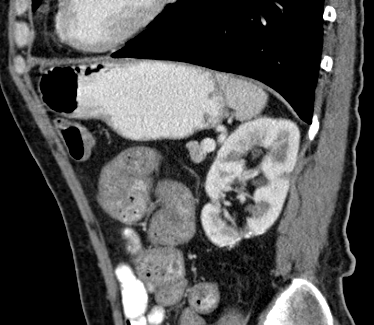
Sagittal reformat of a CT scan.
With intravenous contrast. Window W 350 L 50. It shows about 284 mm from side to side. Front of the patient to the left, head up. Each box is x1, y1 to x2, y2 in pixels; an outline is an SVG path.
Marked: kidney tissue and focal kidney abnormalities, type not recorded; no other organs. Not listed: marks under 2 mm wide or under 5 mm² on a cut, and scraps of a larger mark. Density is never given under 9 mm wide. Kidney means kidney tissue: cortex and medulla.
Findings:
Left kidney tissue: outline M260 117H271L275 119H287L293 121L300 131L297 163L295 165L293 172L291 174H286L283 176L286 178H290V187L278 218L266 233L248 238H243L233 247H219L210 241L202 224V210L206 204L209 203L211 200L210 197L206 193L205 188L207 175L218 154L219 149L228 137L242 123Z.
- Focal lesion of the left kidney, posterior interpolar region, 7 by 4 mm, at x1=281 y1=173 x2=292 y2=179.